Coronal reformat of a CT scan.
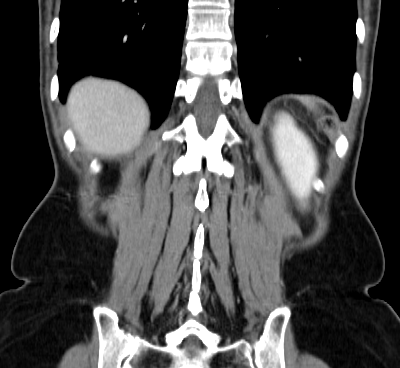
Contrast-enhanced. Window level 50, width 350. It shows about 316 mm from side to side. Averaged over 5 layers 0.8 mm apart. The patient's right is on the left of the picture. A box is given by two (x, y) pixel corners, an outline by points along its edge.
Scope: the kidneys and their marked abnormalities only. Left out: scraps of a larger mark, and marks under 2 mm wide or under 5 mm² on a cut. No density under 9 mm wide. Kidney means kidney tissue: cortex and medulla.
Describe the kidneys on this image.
The right kidney is not seen on this cut. The left renal parenchyma is at (274, 113)-(319, 201).